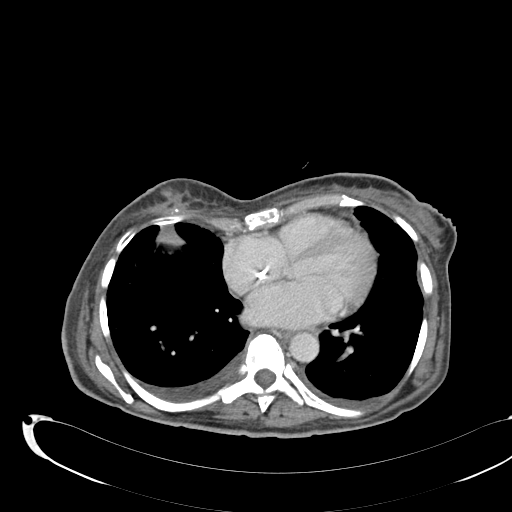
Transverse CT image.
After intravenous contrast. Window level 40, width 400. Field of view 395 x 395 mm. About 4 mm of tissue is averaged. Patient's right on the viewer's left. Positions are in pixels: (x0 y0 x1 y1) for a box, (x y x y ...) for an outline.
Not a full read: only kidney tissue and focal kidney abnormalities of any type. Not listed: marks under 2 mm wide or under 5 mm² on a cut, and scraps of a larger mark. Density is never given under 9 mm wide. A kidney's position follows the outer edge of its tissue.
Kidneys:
The slice lies above the level of the kidneys, by roughly 8 cm; no kidney tissue is cut.